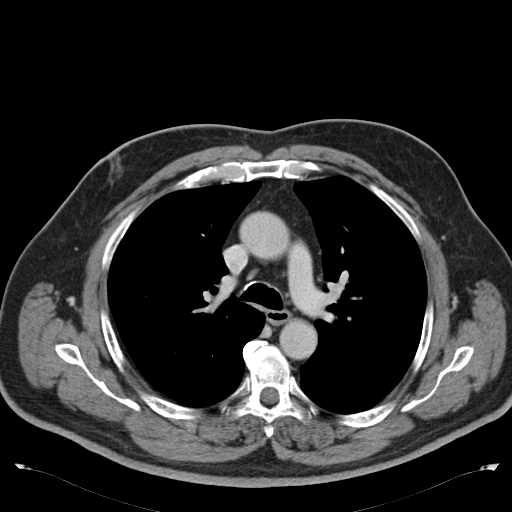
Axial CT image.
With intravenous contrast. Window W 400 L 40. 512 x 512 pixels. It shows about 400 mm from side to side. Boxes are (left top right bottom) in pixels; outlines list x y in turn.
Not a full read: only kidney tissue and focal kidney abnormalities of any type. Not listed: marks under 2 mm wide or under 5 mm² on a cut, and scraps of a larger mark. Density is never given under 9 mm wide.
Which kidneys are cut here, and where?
This slice is roughly 17 cm above the level of the kidneys and shows no kidney.
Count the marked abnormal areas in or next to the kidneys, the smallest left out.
None.